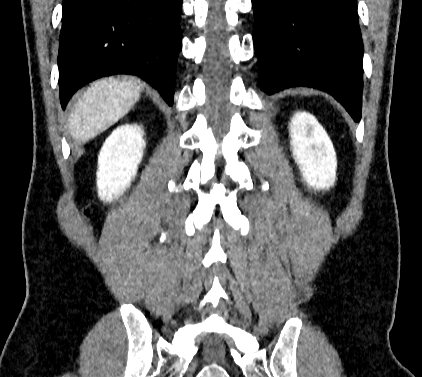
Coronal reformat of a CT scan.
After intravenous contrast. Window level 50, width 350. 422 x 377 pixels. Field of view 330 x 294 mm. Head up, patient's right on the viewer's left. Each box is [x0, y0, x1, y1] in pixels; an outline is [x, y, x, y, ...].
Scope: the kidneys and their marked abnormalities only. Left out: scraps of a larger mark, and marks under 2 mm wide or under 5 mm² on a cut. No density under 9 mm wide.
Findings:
Right kidney [94, 121, 146, 203]. The left renal parenchyma is at [288, 109, 340, 190].
No focal abnormality is marked in either kidney on this image.